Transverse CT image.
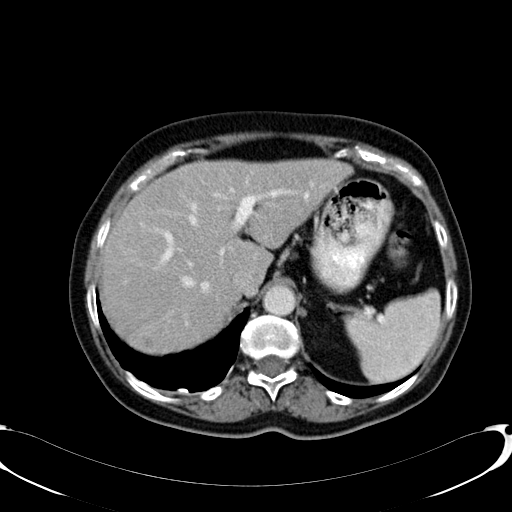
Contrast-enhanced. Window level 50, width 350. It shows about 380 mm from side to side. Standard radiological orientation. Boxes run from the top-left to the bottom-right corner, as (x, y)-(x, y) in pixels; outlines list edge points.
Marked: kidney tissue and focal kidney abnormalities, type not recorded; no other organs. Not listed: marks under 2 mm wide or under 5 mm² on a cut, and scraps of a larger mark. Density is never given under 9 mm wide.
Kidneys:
The slice lies above the level of the kidneys, by less than 3 cm; no kidney tissue is cut.